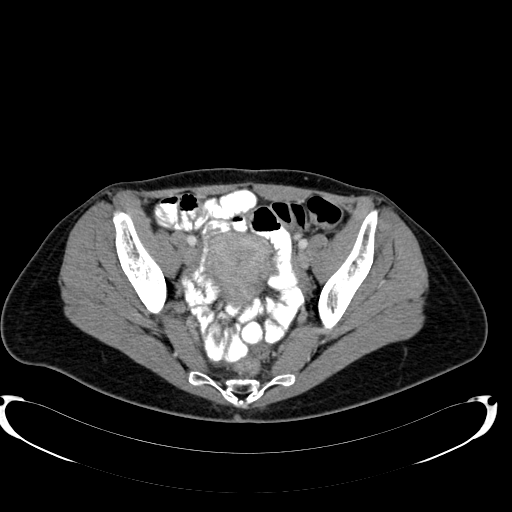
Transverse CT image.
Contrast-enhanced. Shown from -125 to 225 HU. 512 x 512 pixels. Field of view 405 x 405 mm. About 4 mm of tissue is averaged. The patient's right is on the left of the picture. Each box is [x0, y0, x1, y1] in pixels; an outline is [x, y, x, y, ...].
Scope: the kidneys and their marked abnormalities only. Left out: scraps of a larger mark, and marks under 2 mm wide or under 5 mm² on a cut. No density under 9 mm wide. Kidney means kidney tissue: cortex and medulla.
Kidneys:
No kidney is on this slice, which lies about 12 cm below the level of the kidney.